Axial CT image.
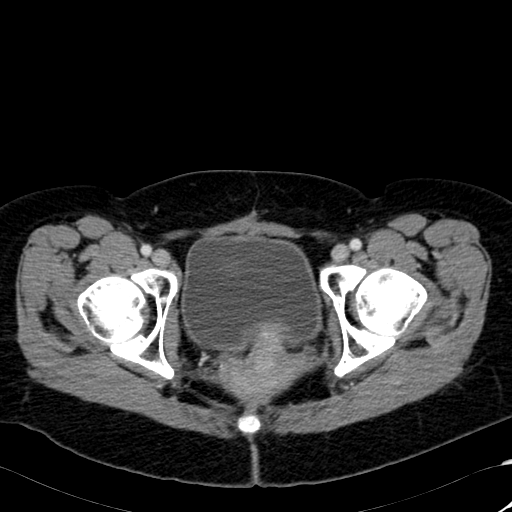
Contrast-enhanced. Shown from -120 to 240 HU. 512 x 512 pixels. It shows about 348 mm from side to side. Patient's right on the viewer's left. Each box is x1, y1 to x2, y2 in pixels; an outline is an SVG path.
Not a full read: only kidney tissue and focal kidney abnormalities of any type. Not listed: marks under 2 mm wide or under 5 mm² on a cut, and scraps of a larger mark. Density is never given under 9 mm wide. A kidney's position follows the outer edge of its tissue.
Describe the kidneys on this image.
This slice is roughly 14 cm below the level of the kidneys and shows no kidney.